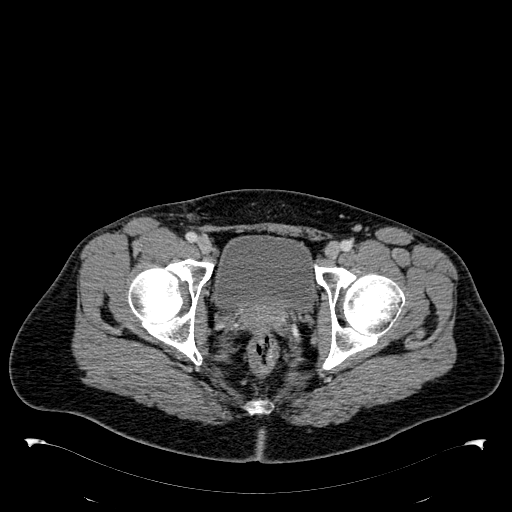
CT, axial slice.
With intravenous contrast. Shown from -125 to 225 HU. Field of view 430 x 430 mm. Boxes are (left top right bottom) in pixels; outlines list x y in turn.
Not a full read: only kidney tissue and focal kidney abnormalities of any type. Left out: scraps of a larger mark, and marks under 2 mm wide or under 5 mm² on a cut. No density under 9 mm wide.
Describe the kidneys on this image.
This slice is roughly 20 cm below the level of the kidneys and shows no kidney.